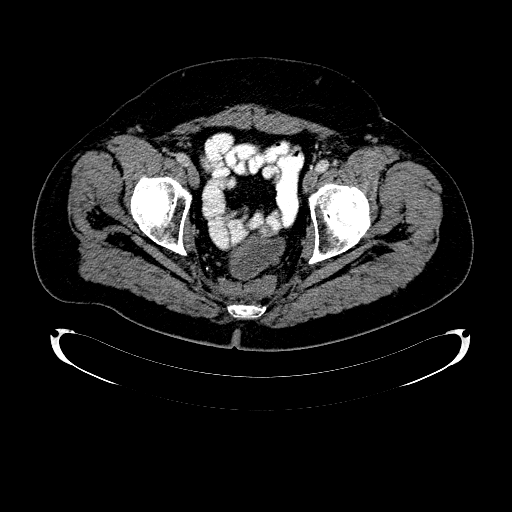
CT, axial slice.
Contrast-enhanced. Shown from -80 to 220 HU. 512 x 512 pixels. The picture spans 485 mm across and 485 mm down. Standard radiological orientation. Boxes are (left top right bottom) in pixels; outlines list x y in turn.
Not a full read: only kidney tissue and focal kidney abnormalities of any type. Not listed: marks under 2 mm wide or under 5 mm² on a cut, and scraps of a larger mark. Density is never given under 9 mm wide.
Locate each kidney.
The slice lies below the level of the kidneys, by about 14 cm; no kidney tissue is cut.
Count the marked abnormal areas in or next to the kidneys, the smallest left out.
None.